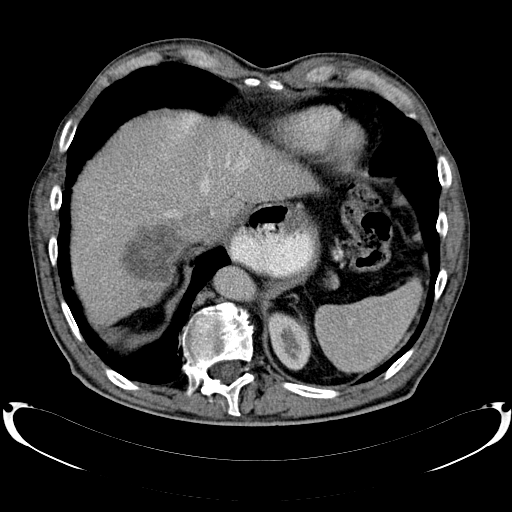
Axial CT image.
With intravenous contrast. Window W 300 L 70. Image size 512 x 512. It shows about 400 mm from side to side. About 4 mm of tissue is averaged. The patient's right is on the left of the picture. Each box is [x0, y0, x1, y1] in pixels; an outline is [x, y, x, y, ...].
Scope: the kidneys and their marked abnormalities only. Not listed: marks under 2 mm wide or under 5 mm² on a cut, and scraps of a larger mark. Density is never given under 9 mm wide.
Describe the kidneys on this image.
No right kidney on this image. Left kidney tissue: outline [275, 314, 291, 317, 292, 319, 298, 321, 299, 323, 305, 326, 308, 335, 308, 341, 310, 342, 310, 356, 308, 357, 305, 366, 301, 369, 289, 369, 276, 356, 273, 345, 271, 344, 270, 337, 270, 320, 271, 316], cut through its upper third.
No focal lesion is recorded in the left kidney on this cut.